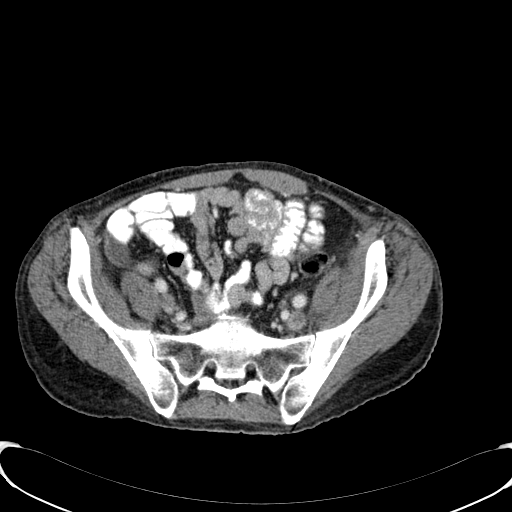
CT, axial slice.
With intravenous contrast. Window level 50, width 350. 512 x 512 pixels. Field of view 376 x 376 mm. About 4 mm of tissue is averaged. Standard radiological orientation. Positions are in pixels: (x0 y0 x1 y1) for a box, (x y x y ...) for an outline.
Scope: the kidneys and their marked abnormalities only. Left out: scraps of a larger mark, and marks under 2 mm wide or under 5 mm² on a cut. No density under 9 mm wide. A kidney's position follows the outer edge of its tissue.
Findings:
No kidney is on this slice, which lies about 9 cm below the level of the kidneys.